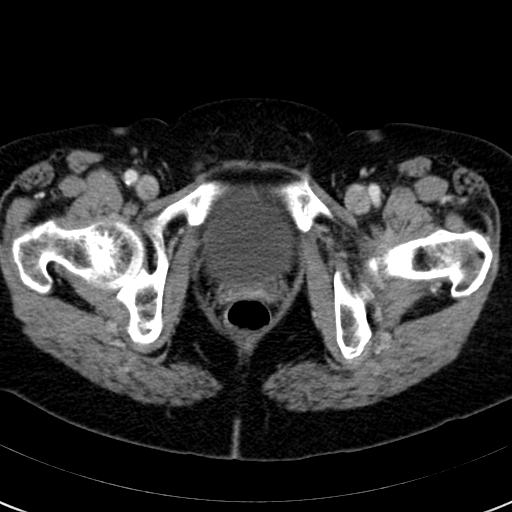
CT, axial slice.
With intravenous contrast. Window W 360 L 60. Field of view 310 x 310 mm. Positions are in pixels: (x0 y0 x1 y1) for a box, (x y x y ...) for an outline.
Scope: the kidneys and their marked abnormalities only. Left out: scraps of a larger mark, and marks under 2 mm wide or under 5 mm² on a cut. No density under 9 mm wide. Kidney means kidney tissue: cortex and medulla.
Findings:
This slice is about 22 cm below the level of the kidneys and shows no kidney.